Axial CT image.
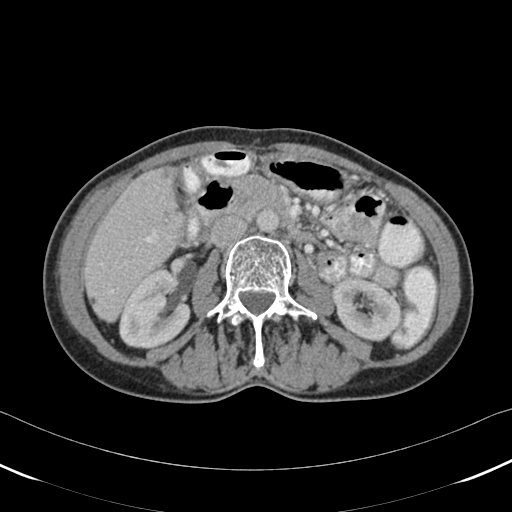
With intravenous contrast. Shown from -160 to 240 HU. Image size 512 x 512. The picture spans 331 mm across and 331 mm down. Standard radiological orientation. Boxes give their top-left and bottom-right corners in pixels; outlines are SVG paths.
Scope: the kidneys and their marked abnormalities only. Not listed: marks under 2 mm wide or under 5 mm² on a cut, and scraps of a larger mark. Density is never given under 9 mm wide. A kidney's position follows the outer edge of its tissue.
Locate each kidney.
The right renal parenchyma is at x1=117 y1=267 x2=192 y2=350, cut through its interpolar region. Left kidney x1=332 y1=276 x2=403 y2=344, at the level of its lower pole.
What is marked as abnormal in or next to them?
No focal lesion is recorded in the left kidney on this cut.